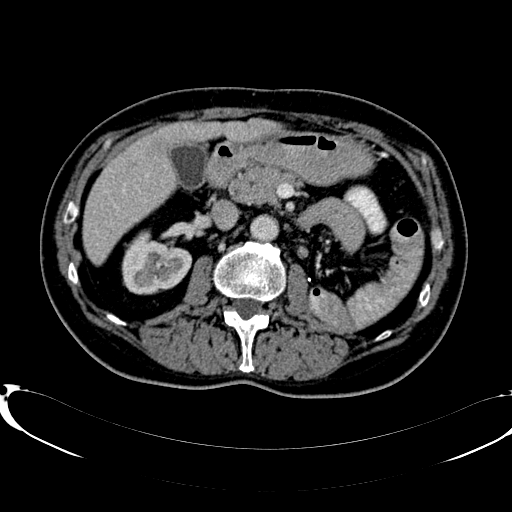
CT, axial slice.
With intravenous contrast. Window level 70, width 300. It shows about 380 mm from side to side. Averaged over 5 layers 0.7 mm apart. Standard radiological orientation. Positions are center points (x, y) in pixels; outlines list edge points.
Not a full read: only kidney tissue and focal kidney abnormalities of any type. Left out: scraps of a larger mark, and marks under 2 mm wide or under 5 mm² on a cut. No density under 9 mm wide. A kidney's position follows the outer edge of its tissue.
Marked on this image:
Right kidney tissue: outline (143, 230) (150, 230) (151, 239) (156, 243) (166, 245) (168, 248) (183, 249) (184, 251) (189, 252) (192, 256) (192, 265) (189, 271) (187, 272) (185, 278) (181, 282) (176, 284) (174, 287) (168, 288) (167, 290) (160, 290) (158, 292) (155, 292) (154, 294) (144, 295) (136, 294) (135, 292) (129, 291) (129, 289) (125, 286) (123, 275) (123, 261) (125, 252) (127, 251) (129, 244) (132, 242) (133, 238), cut through its upper pole. There is no left kidney.
No focal abnormality is marked in the right kidney on this image.